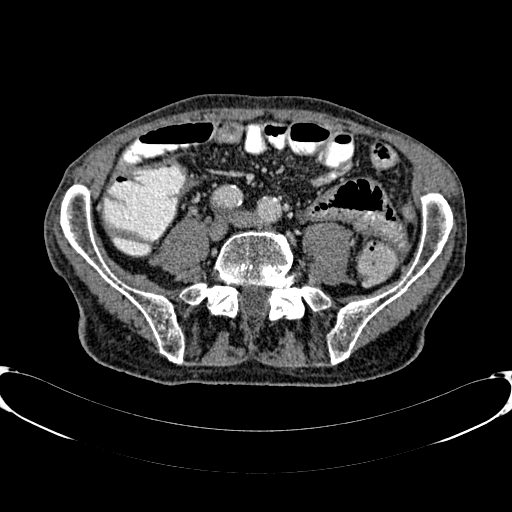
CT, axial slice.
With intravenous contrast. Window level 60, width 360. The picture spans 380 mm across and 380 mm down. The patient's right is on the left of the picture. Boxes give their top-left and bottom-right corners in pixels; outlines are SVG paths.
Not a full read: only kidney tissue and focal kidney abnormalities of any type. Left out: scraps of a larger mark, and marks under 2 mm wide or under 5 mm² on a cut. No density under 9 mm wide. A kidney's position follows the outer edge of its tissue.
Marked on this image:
This slice is roughly 7 cm below the level of the kidneys and shows no kidney.